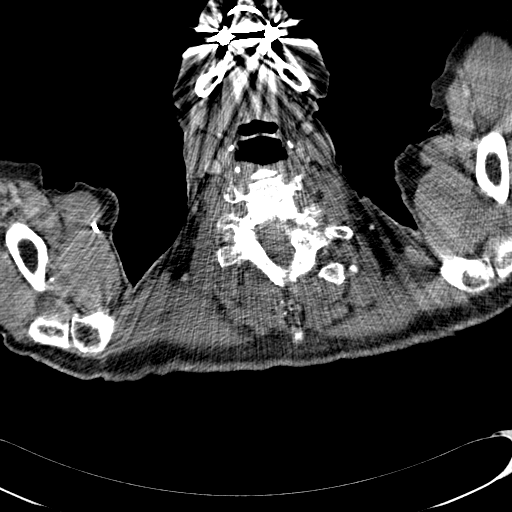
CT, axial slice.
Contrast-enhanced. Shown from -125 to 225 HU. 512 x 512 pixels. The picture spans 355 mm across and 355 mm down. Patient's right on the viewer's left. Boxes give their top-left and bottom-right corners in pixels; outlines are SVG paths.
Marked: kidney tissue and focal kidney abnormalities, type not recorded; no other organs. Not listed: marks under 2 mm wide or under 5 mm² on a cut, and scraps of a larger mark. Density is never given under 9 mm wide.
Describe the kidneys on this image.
No kidney is on this slice, which lies about 28 cm above the level of the kidneys.